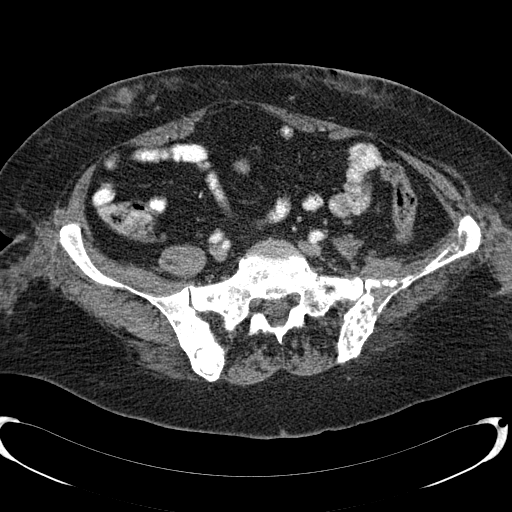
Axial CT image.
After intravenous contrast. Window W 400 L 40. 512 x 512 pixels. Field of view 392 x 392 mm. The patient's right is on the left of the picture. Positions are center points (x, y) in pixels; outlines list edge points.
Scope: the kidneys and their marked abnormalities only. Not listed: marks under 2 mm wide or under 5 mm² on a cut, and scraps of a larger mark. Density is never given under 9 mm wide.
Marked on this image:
This slice is roughly 8 cm below the level of the kidneys and shows no kidney.